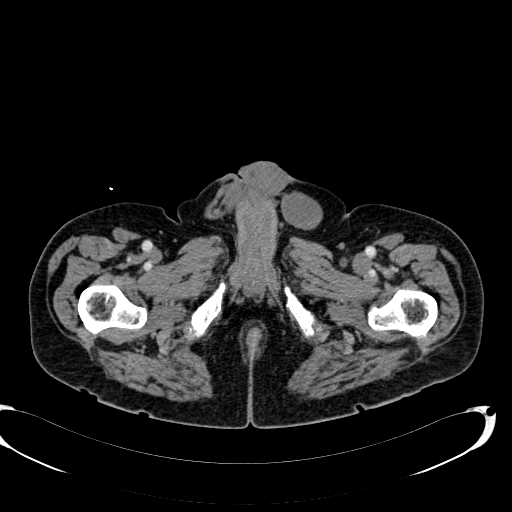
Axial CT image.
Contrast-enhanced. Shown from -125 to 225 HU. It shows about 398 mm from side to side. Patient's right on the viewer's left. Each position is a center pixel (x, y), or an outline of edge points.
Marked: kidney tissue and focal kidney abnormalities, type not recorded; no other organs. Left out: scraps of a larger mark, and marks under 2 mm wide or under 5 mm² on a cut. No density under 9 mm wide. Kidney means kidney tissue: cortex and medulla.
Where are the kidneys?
The slice lies below the level of the kidneys, by about 26 cm; no kidney tissue is cut.
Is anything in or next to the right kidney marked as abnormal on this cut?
No.
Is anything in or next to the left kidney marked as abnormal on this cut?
No.